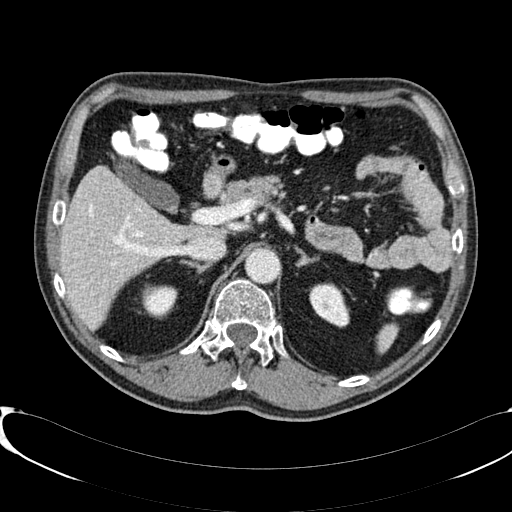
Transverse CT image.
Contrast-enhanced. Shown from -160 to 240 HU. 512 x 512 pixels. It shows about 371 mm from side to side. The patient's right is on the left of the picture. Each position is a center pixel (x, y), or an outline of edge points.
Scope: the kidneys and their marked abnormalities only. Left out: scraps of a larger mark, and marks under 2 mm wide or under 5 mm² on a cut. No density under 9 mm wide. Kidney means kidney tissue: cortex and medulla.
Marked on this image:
Right kidney tissue: outline (156, 288) (174, 288) (177, 291) (177, 298) (175, 299) (174, 305) (167, 312) (160, 313) (159, 315) (155, 315) (154, 313) (150, 313) (145, 308) (144, 305) (144, 293) (145, 291) (146, 290) (155, 290), at the level of its upper third. Left kidney tissue: outline (320, 284) (330, 284) (331, 286) (337, 288) (341, 293) (342, 297) (344, 298) (346, 308) (348, 309) (349, 322) (346, 326) (337, 326) (336, 324) (330, 323) (327, 320) (323, 319) (321, 316) (317, 315) (311, 302) (311, 291) (313, 287) (319, 286), at the level of its upper third.
No focal abnormality is marked in either kidney on this image.